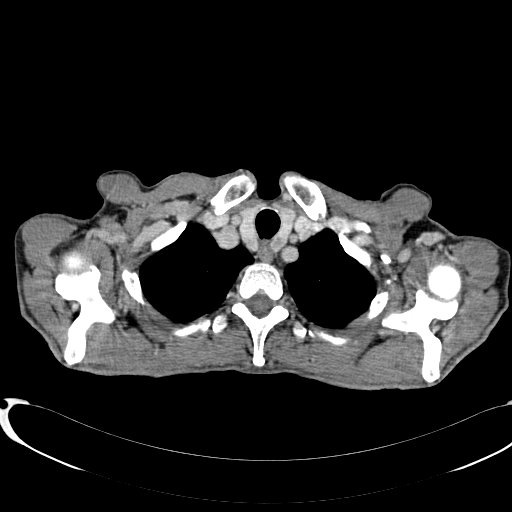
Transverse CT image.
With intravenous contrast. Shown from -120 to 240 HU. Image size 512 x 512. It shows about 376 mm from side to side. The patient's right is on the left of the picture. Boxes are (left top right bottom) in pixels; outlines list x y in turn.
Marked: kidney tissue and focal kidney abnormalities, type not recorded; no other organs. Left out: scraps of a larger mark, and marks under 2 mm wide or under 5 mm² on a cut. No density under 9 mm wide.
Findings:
The slice lies above the level of the kidneys, by about 24 cm; no kidney tissue is cut.